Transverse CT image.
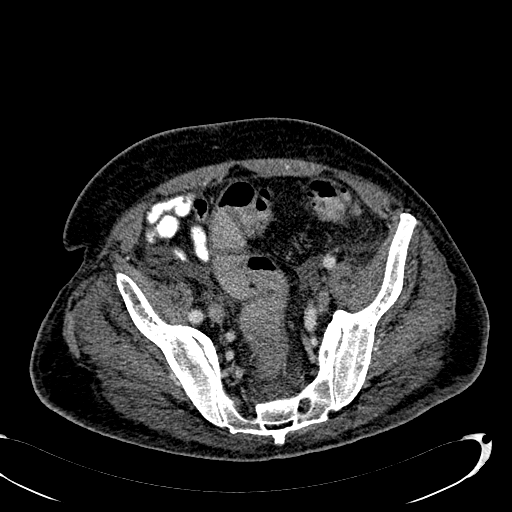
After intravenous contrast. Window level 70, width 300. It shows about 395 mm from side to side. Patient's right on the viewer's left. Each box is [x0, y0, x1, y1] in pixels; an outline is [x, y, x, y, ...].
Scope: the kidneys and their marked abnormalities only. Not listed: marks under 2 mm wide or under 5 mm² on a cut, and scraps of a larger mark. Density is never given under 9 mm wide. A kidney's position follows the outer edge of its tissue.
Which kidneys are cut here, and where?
No kidney is on this slice, which lies roughly 6 cm below the level of the kidneys.
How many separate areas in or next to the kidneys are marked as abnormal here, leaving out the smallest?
None.